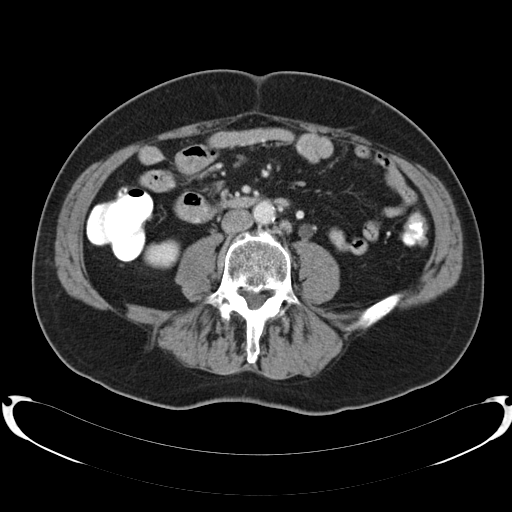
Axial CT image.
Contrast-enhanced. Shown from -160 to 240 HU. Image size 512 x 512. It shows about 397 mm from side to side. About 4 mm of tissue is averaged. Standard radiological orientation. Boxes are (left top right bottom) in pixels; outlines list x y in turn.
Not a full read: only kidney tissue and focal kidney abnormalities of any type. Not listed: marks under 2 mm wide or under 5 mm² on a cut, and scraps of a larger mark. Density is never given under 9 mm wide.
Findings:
The right renal parenchyma is at (144 240 180 268); the slice crosses its lower pole. No left kidney on this image.
No focal abnormality is marked in the right kidney on this image.